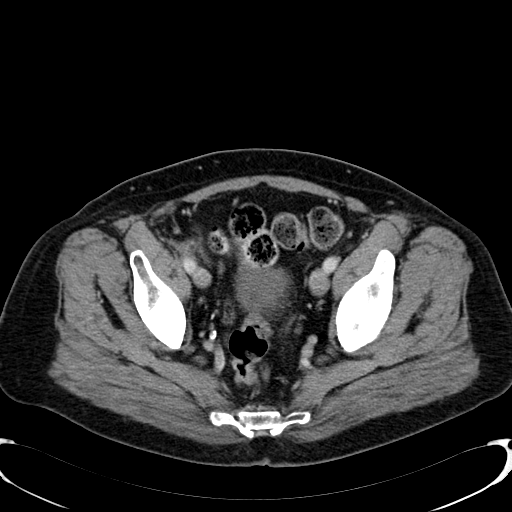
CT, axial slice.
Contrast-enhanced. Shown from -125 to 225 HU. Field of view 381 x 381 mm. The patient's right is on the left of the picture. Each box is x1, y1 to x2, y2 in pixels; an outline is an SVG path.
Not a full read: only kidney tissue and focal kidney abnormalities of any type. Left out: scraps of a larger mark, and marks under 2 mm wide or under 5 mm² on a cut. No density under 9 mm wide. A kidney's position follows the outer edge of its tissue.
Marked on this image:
The slice lies below the level of the kidneys, by about 14 cm; no kidney tissue is cut.